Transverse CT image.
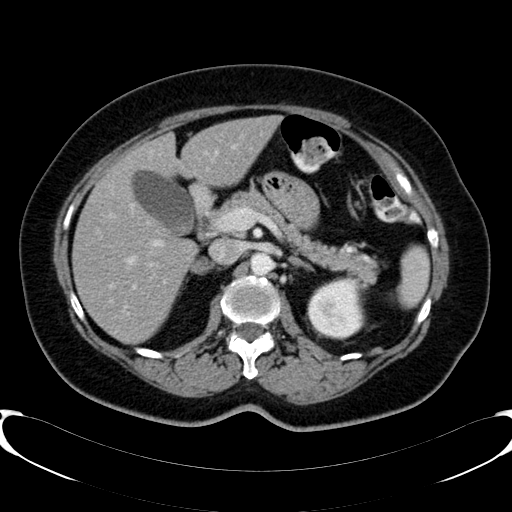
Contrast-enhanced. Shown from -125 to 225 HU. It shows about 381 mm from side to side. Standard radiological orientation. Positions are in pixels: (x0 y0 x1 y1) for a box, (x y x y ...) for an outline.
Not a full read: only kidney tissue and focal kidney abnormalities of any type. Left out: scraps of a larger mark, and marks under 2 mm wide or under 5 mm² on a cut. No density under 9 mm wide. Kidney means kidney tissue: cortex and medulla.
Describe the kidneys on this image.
This cut lies at the very end of the right kidney. Left kidney tissue: (307 278 365 341), cut through its upper pole.
No focal lesion is recorded in the left kidney on this cut.